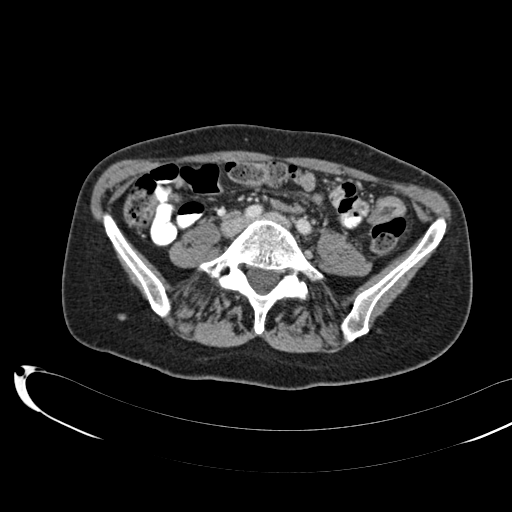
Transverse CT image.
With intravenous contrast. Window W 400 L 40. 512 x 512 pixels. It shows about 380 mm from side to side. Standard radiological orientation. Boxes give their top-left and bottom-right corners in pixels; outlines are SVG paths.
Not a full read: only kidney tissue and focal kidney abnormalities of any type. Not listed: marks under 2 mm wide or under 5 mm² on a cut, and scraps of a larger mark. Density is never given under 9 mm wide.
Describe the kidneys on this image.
This slice is about 6 cm below the level of the kidneys and shows no kidney.